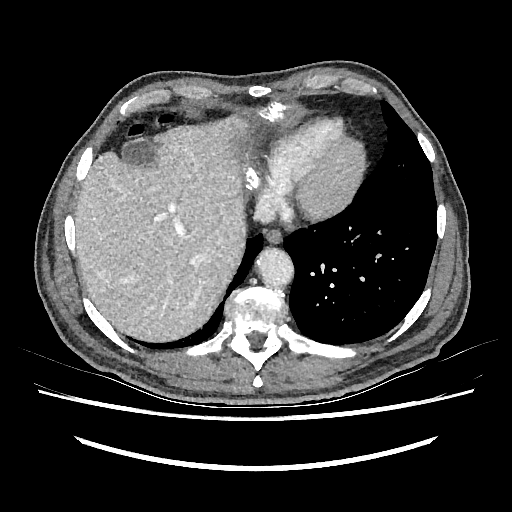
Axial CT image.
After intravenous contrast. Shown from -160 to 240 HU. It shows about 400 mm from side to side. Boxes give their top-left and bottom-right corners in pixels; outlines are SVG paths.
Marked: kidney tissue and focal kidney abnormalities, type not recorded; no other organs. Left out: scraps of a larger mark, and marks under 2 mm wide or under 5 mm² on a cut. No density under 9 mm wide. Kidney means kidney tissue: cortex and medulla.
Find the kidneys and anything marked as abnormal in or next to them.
No kidney is on this slice, which lies about 5 cm above the level of the kidneys.